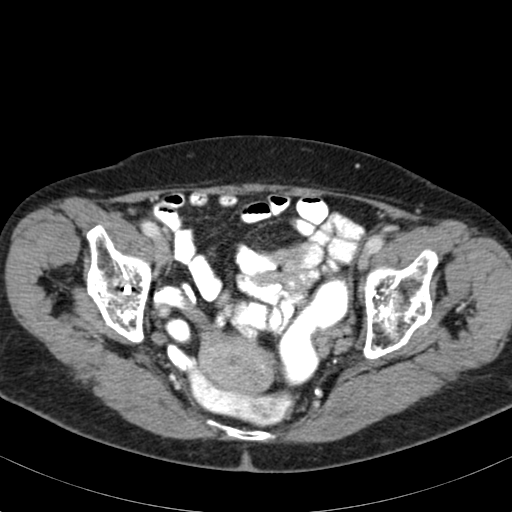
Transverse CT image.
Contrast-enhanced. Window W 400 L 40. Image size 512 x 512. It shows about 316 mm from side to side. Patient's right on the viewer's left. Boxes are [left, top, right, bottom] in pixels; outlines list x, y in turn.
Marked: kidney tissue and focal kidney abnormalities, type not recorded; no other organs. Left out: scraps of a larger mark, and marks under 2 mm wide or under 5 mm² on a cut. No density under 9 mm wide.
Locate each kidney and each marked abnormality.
The slice lies below the level of the kidneys, by about 14 cm; no kidney tissue is cut.